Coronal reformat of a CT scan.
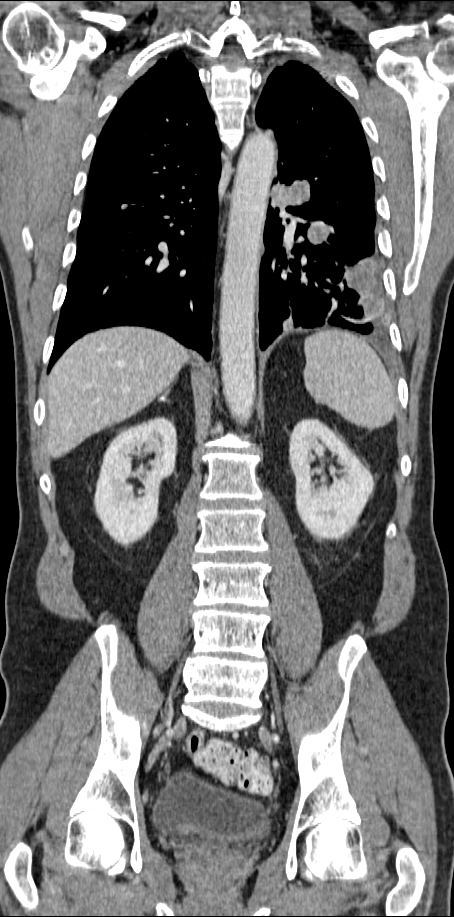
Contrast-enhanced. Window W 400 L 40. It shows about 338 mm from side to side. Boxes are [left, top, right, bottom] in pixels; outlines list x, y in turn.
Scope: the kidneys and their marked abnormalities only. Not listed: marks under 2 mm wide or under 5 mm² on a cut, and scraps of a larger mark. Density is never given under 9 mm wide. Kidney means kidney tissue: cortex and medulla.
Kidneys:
Right kidney tissue: outline [154, 417, 167, 417, 168, 420, 175, 427, 175, 468, 170, 476, 160, 481, 157, 493, 158, 512, 156, 520, 151, 528, 140, 540, 137, 540, 133, 544, 121, 544, 106, 530, 104, 522, 101, 520, 94, 506, 94, 496, 96, 493, 100, 466, 104, 462, 105, 454, 112, 444, 112, 442, 121, 433, 126, 429, 130, 429, 134, 425, 139, 425, 145, 421, 150, 421]. Left kidney tissue: outline [310, 417, 314, 419, 321, 419, 348, 446, 348, 448, 373, 476, 374, 486, 370, 493, 369, 499, 357, 522, 351, 530, 342, 538, 322, 538, 320, 536, 313, 534, 304, 524, 297, 512, 296, 483, 289, 456, 289, 448, 291, 446, 291, 437, 294, 428, 300, 421, 303, 419, 308, 419].
No lesion is recorded in either kidney on this cut.